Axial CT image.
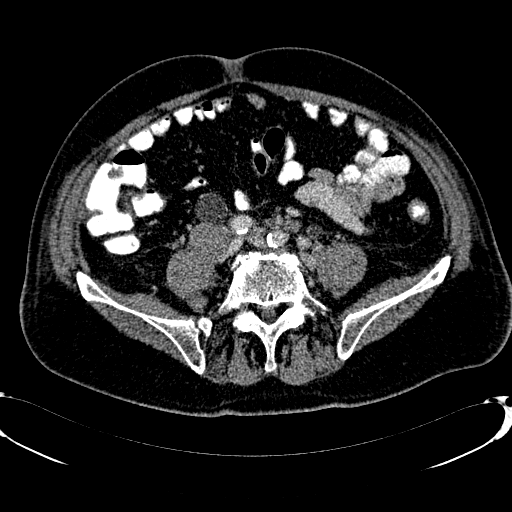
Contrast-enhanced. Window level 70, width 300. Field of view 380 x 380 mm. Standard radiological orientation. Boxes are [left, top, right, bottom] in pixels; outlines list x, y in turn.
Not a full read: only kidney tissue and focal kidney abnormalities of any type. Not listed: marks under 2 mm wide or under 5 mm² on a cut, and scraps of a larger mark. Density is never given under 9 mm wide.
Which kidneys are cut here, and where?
The slice lies below the level of the kidneys, by about 4 cm; no kidney tissue is cut.
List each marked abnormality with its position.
None.